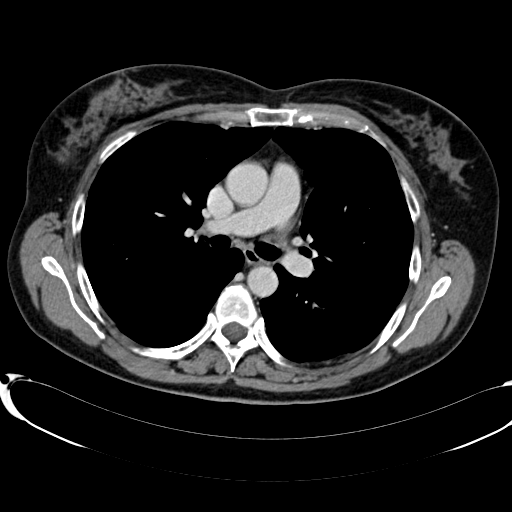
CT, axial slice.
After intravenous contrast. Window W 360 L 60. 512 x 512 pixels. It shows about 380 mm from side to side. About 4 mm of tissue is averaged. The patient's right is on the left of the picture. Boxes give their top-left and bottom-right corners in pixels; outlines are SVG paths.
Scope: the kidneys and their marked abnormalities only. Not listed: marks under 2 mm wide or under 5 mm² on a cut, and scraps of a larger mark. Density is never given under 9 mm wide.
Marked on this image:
The slice lies above the level of the kidneys, by about 18 cm; no kidney tissue is cut.